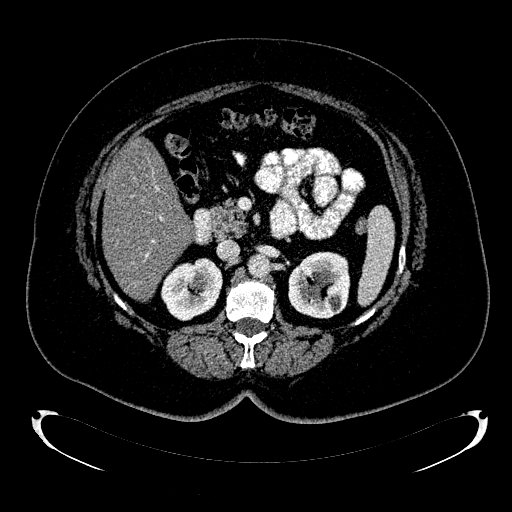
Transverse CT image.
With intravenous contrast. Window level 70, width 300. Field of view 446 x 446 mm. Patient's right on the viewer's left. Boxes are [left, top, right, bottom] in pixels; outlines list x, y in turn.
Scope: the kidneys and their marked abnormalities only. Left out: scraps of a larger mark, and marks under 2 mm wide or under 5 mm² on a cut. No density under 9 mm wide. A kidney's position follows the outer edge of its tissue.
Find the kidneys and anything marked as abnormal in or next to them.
Right kidney [160, 256, 225, 323], cut through its upper pole. Left kidney tissue: outline [317, 253, 338, 254, 344, 257, 347, 261, 349, 274, 349, 292, 347, 304, 346, 307, 343, 310, 340, 310, 342, 305, 342, 298, 337, 294, 332, 294, 327, 300, 328, 303, 331, 306, 331, 310, 335, 312, 335, 315, 331, 318, 317, 318, 304, 315, 303, 313, 297, 311, 289, 300, 289, 279, 292, 275, 292, 272, 305, 258].
- The left kidney has a lesion of 1.6 x 1.3 cm, posterolateral part, at [326, 293, 343, 313]; attenuation near 25 HU, lower than the kidney tissue beside it (about 160 HU).
The right kidney shows no marked lesion here.